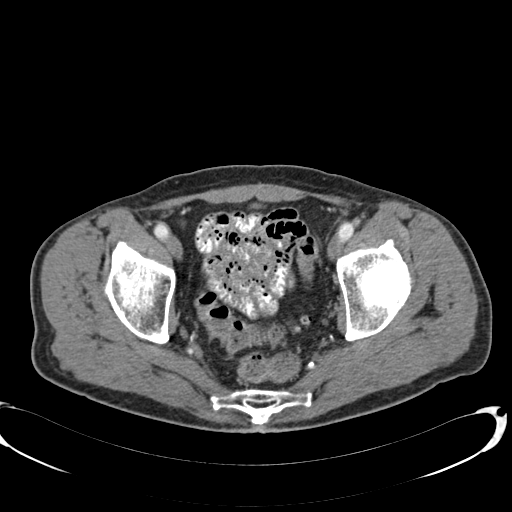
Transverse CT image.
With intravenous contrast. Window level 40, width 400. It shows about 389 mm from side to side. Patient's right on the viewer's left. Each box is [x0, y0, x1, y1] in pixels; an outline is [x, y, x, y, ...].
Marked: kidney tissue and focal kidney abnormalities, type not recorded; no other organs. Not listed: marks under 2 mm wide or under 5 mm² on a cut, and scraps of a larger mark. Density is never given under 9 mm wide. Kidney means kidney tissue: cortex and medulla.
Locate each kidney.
The slice lies below the level of the kidney, by roughly 14 cm; no kidney tissue is cut.
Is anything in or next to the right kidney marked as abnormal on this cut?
No.
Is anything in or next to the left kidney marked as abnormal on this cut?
No.